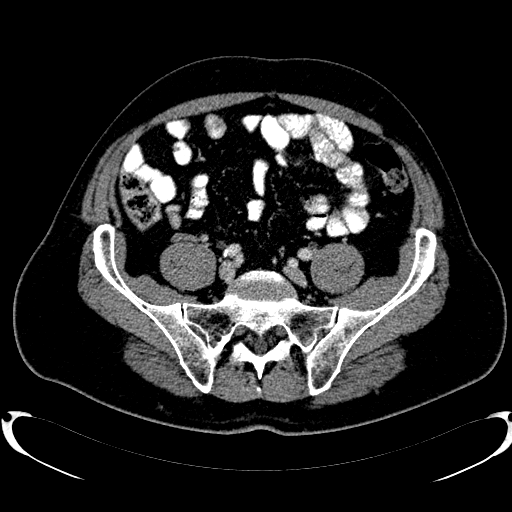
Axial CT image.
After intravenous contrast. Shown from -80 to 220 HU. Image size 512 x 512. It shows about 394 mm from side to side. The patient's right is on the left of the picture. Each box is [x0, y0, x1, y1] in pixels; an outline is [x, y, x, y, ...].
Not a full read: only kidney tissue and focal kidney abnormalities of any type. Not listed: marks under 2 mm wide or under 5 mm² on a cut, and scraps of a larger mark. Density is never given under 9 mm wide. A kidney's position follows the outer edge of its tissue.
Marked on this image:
The slice lies below the level of the kidneys, by about 7 cm; no kidney tissue is cut.